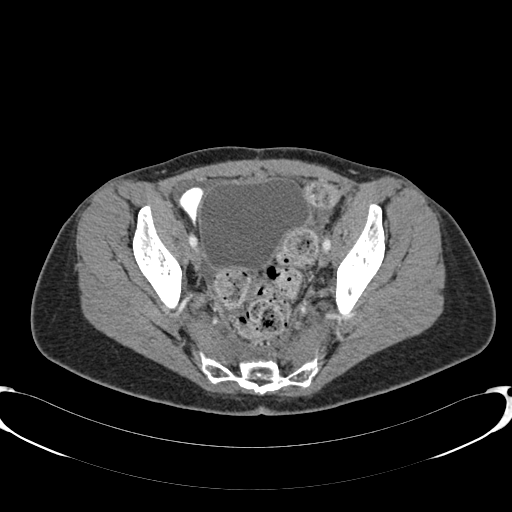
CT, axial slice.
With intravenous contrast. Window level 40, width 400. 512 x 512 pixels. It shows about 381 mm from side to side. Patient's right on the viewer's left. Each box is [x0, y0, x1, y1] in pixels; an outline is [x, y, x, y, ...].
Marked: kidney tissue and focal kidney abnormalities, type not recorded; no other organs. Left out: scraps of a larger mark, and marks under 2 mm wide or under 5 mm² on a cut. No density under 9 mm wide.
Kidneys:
This slice is about 11 cm below the level of the kidneys and shows no kidney.